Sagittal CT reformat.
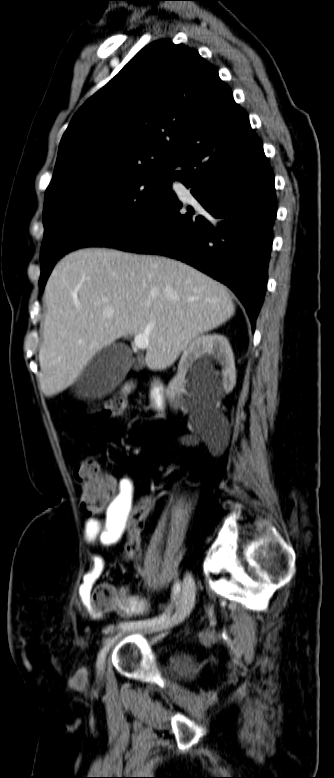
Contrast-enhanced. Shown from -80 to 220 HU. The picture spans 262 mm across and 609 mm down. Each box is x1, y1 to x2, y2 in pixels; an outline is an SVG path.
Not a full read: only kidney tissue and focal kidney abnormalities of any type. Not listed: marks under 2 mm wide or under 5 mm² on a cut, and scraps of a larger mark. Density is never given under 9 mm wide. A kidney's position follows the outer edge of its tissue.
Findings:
Right kidney tissue: outline M211 333H218L226 337L231 346L234 355V365L236 372V382L232 392H226L223 377L219 375L220 370L218 360L212 356H206L200 358L194 364L188 375L186 382L182 386L180 391V400L176 404H170L167 400L168 387L171 380L177 374L181 354L184 348L188 346L190 342L197 339L201 335Z.
No abnormality is recorded in the right kidney on this cut.